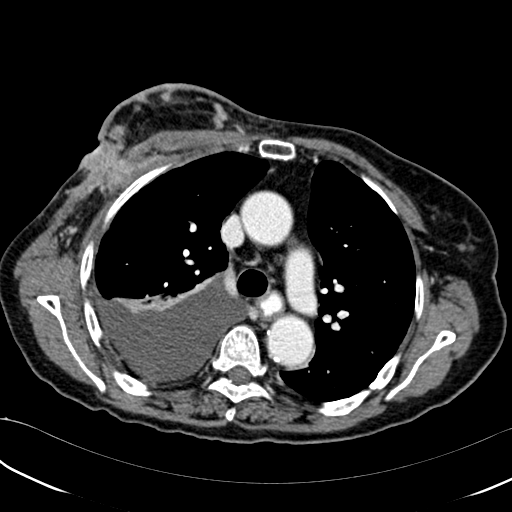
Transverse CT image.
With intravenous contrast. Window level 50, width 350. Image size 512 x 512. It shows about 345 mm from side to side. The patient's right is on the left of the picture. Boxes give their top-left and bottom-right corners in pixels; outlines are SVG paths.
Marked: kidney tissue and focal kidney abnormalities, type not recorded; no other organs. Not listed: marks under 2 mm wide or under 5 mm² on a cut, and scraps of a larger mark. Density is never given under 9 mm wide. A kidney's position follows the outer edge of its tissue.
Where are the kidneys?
This slice is about 15 cm above the level of the kidney and shows no kidney.
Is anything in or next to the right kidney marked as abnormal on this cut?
No.
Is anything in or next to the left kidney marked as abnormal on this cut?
No.